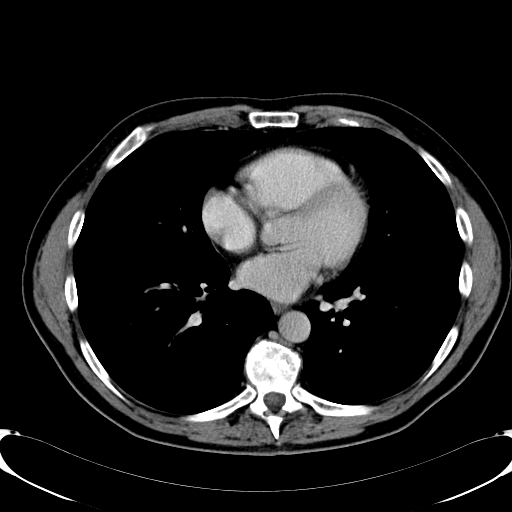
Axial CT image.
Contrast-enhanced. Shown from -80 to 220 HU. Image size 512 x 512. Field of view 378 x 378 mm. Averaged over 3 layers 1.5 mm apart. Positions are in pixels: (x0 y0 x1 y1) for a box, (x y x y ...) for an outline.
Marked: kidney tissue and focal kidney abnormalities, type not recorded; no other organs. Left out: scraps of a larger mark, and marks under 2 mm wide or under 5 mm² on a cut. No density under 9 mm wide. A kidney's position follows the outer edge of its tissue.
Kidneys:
This slice is roughly 12 cm above the level of the kidney and shows no kidney.